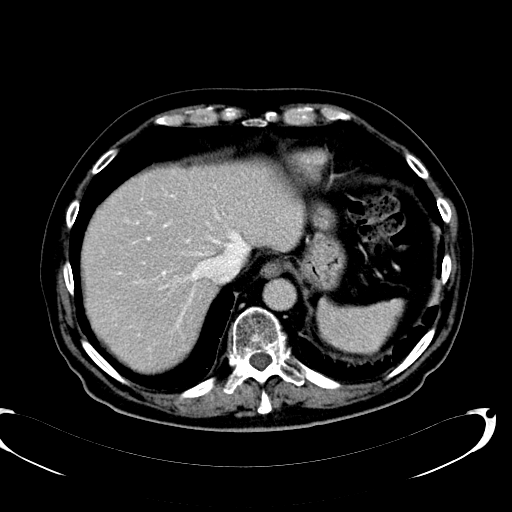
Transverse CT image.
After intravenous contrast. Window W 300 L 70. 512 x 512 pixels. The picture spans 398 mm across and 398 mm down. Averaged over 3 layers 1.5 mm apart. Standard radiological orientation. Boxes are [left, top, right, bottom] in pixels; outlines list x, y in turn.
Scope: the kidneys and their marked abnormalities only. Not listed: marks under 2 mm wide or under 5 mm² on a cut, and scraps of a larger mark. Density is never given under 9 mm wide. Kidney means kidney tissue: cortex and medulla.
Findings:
No kidney is on this slice, which lies about 5 cm above the level of the kidneys.